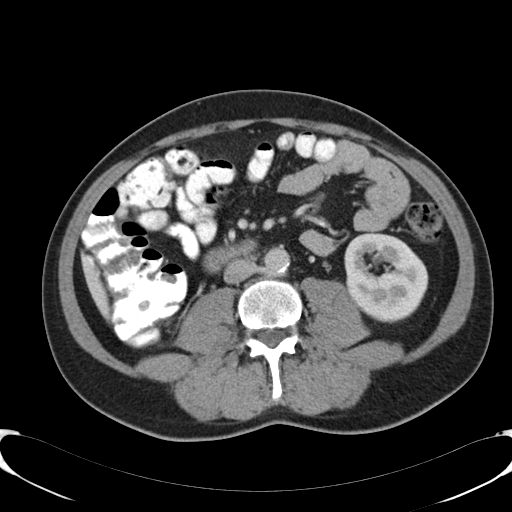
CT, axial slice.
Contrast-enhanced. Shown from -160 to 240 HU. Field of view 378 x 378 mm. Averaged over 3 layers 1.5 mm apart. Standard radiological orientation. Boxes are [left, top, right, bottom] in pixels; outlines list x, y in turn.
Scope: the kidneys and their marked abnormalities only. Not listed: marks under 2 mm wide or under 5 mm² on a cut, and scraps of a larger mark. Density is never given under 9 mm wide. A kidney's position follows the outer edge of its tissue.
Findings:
The right kidney is absent. The left renal parenchyma is at [343, 232, 430, 323].